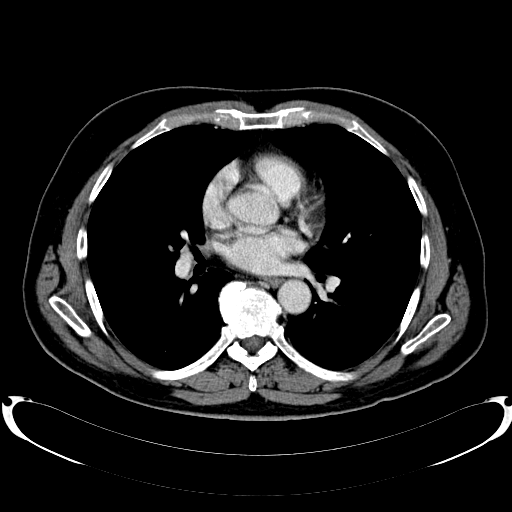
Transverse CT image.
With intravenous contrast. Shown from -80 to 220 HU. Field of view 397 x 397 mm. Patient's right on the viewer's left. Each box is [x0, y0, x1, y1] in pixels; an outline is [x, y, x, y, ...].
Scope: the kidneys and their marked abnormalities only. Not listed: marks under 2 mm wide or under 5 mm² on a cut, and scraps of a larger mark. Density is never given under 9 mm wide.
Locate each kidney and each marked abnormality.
The slice lies above the level of the kidneys, by roughly 14 cm; no kidney tissue is cut.